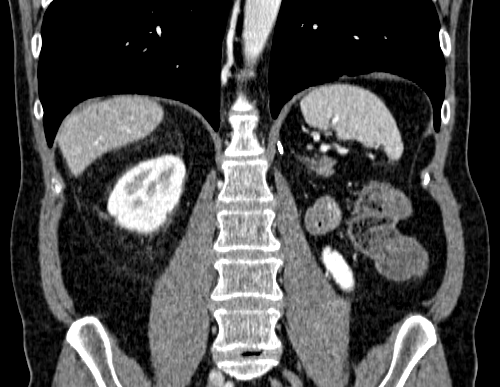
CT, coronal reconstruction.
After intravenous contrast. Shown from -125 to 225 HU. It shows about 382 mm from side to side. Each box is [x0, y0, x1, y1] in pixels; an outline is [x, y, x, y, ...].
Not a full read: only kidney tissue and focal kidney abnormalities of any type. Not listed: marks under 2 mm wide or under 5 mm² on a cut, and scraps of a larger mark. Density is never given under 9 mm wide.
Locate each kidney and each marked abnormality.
Right kidney tissue: outline [161, 155, 176, 155, 182, 159, 186, 167, 182, 192, 177, 203, 177, 206, 167, 219, 165, 225, 155, 234, 144, 236, 142, 234, 136, 234, 130, 230, 125, 230, 121, 226, 117, 226, 107, 210, 107, 203, 109, 201, 111, 191, 114, 189, 116, 183, 120, 177, 131, 167, 145, 159, 155, 159]. No left kidney on this image.